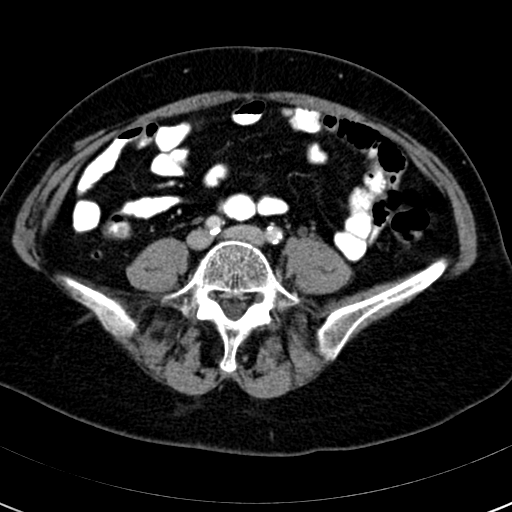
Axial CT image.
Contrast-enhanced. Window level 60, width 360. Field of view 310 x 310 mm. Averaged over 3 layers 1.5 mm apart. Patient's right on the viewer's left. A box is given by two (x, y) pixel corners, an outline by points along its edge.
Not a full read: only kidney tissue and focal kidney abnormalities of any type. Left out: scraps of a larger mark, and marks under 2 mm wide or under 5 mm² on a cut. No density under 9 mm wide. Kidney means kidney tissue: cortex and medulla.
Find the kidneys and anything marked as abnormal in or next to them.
The slice lies below the level of the kidneys, by about 7 cm; no kidney tissue is cut.